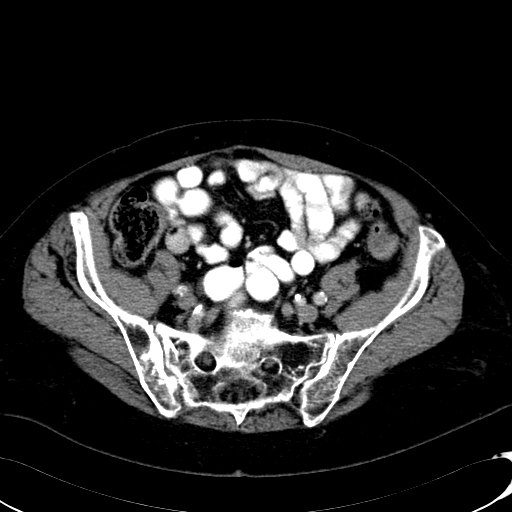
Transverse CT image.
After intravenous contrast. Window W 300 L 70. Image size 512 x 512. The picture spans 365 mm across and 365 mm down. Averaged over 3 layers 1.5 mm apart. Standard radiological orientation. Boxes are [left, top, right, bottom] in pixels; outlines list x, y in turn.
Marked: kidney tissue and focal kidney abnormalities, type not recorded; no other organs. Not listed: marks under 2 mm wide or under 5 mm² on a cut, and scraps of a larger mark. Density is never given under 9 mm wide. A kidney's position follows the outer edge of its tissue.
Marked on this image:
The slice lies below the level of the kidneys, by roughly 6 cm; no kidney tissue is cut.